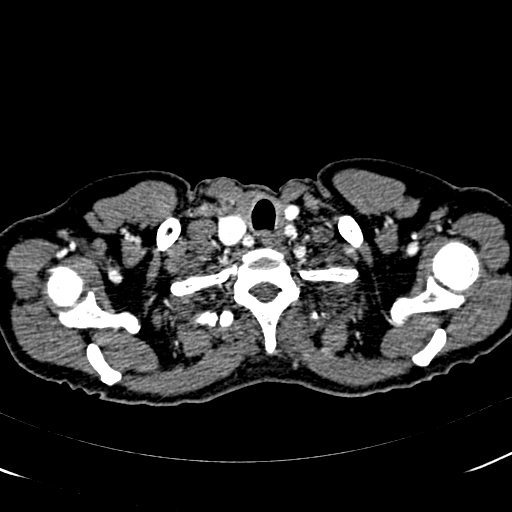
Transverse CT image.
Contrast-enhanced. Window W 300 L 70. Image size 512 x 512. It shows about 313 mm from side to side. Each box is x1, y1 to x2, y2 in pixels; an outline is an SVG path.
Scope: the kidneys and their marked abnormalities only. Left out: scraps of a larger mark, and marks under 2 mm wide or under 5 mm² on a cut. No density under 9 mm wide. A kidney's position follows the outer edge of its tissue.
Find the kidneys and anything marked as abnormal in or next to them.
No kidney is on this slice, which lies about 23 cm above the level of the kidneys.